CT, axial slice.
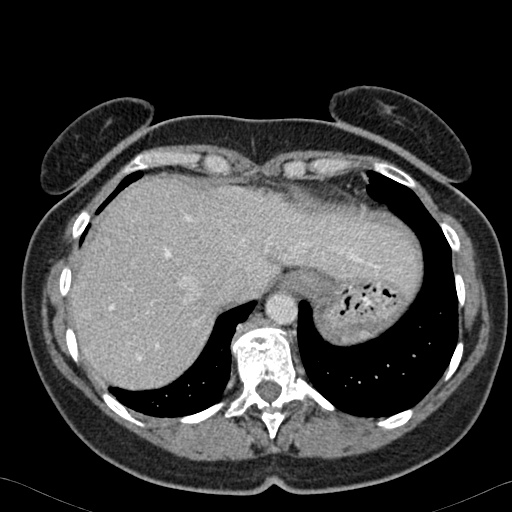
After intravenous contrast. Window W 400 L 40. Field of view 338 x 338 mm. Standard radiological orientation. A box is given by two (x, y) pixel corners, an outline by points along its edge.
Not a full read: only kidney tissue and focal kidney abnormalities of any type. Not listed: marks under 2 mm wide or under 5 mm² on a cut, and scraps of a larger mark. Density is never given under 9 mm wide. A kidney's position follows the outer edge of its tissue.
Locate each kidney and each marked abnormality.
This slice is less than 3 cm above the level of the kidneys and shows no kidney.